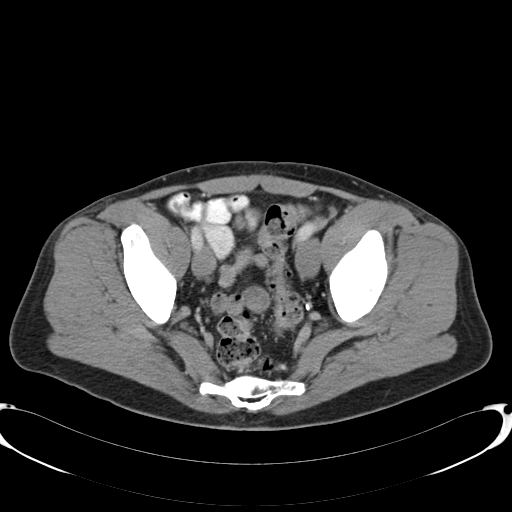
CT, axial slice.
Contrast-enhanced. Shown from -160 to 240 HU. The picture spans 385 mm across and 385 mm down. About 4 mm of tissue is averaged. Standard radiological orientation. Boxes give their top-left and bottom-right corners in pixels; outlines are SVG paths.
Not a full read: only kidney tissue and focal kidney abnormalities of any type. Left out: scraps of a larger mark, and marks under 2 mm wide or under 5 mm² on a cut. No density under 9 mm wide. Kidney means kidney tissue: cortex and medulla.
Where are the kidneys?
This slice is about 12 cm below the level of the kidneys and shows no kidney.
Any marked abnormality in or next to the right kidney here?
No.
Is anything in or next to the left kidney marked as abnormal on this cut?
No.